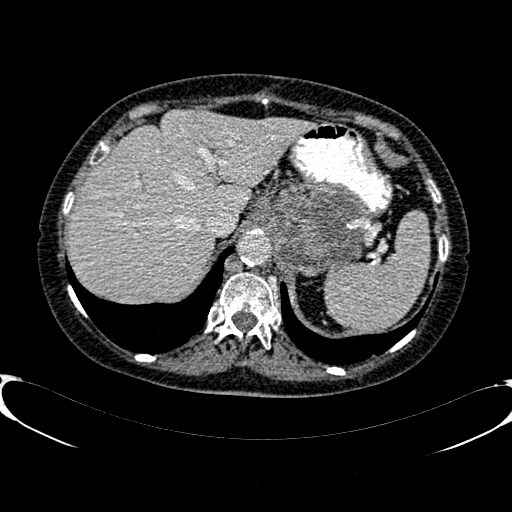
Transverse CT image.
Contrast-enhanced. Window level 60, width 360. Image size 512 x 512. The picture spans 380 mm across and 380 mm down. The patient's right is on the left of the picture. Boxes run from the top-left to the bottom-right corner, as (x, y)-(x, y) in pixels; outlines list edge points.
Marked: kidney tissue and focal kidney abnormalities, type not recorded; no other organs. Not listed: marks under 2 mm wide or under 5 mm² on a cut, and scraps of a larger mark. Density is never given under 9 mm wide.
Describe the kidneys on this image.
No kidney is on this slice, which lies roughly 5 cm above the level of the kidney.